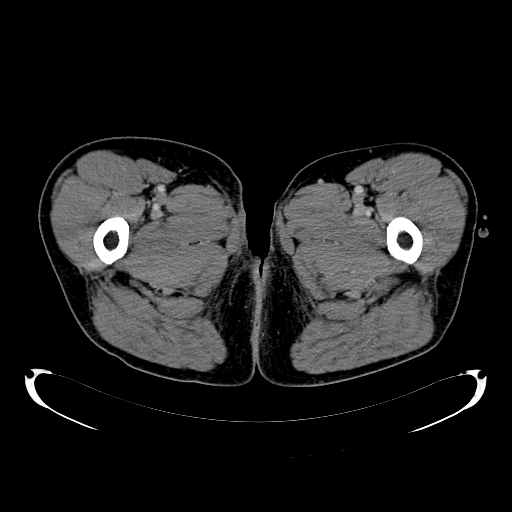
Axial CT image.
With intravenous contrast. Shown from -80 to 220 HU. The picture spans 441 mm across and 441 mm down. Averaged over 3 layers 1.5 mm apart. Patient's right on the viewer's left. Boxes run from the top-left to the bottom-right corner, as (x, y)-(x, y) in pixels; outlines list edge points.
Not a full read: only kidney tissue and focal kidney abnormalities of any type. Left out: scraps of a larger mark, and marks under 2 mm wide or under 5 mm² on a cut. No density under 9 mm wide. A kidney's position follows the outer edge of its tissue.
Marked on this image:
No kidney is on this slice, which lies roughly 24 cm below the level of the kidneys.